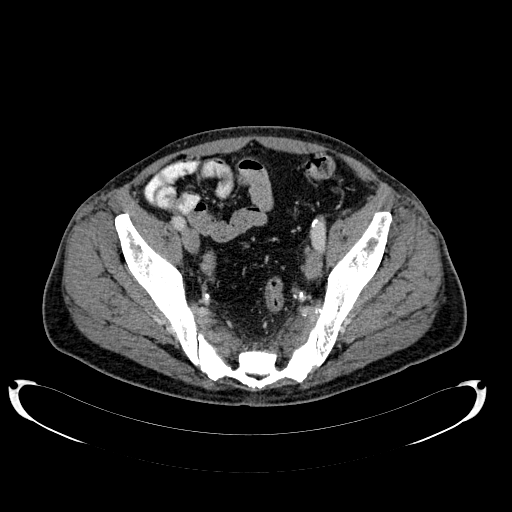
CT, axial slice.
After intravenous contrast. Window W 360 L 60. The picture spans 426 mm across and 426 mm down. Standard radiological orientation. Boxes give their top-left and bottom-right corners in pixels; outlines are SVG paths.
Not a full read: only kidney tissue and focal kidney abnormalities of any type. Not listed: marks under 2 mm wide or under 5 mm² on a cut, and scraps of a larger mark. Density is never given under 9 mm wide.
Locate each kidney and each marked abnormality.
This slice is about 10 cm below the level of the kidneys and shows no kidney.